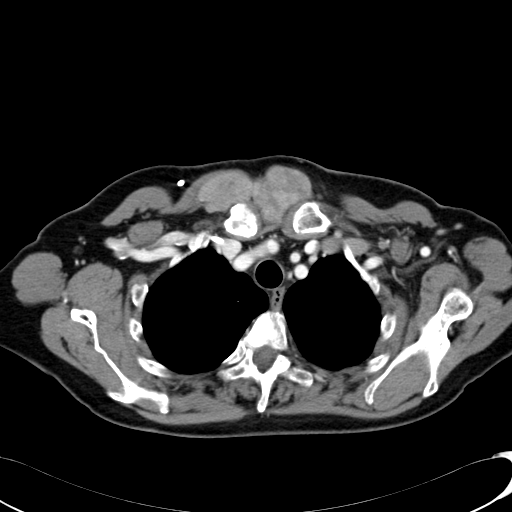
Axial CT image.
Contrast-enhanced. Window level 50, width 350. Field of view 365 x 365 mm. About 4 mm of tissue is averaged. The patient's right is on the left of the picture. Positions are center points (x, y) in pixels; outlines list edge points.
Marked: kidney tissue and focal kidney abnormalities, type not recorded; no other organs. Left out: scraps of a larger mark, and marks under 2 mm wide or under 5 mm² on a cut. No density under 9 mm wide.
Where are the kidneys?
The slice lies above the level of the kidneys, by about 20 cm; no kidney tissue is cut.
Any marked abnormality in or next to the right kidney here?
No.
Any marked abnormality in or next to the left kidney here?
No.